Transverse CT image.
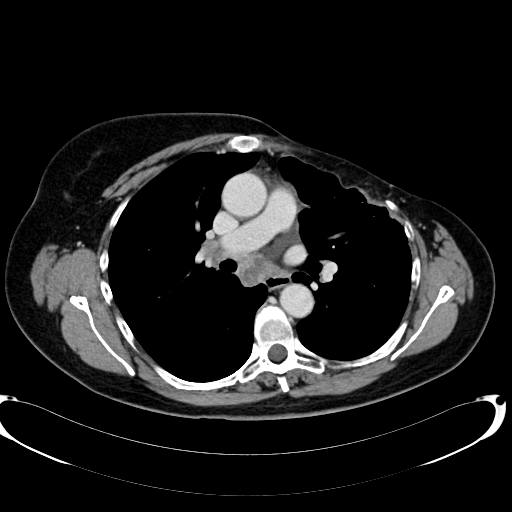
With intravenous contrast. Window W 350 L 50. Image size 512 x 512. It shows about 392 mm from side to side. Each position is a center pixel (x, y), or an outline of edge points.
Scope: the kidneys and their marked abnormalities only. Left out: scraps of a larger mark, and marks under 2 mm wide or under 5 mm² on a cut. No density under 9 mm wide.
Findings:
This slice is roughly 16 cm above the level of the kidneys and shows no kidney.